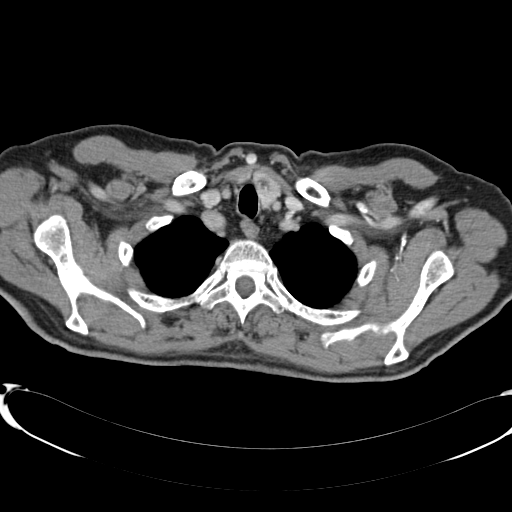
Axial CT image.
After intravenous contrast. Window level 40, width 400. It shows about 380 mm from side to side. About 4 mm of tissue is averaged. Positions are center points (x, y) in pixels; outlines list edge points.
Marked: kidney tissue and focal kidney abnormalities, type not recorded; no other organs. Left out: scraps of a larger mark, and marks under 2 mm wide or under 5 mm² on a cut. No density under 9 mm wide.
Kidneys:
No kidney is on this slice, which lies about 30 cm above the level of the kidney.